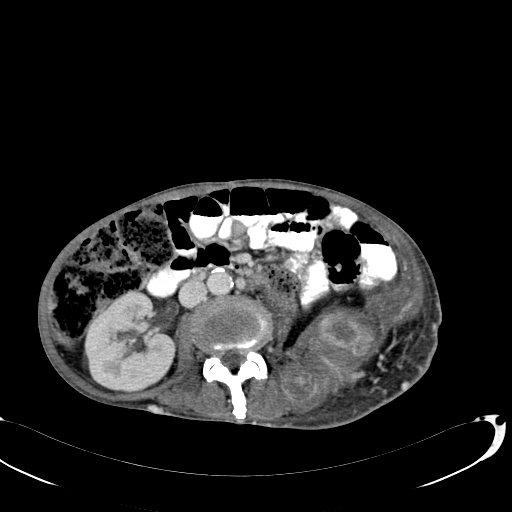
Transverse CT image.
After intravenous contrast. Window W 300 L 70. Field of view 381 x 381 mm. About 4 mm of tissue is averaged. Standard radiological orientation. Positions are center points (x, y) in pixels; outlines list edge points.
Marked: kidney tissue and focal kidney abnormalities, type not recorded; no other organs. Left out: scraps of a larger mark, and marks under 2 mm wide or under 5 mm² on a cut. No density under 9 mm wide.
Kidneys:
Right kidney tissue: outline (130, 292) (139, 292) (147, 296) (153, 304) (153, 312) (150, 315) (146, 316) (142, 320) (143, 321) (132, 330) (129, 329) (127, 332) (119, 332) (117, 334) (117, 338) (120, 341) (125, 340) (126, 345) (129, 347) (129, 350) (127, 350) (124, 353) (124, 356) (129, 357) (132, 353) (145, 354) (148, 351) (146, 342) (159, 334) (168, 336) (174, 342) (175, 349) (173, 360) (170, 367) (160, 380) (137, 391) (124, 392) (120, 390) (112, 390) (96, 381) (90, 369) (90, 358) (87, 354) (85, 342) (93, 321) (114, 303), cut through its mid portion. The left renal fossa holds no kidney.
No focal abnormality is marked in the right kidney on this image.